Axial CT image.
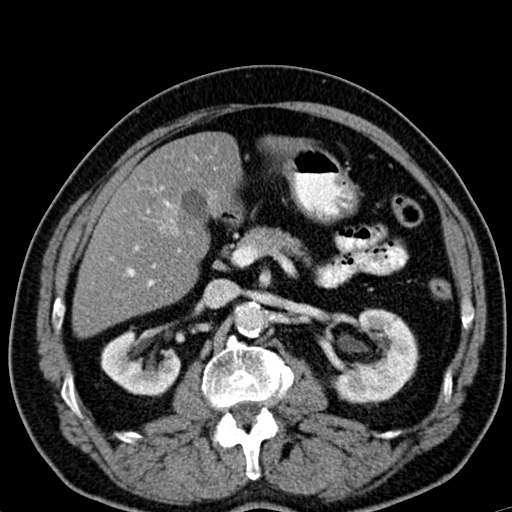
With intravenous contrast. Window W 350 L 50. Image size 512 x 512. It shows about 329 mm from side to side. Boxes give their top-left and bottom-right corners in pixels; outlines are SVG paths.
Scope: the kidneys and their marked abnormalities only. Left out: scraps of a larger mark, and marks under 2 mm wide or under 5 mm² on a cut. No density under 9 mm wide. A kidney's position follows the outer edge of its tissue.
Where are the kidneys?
Right kidney tissue: outline M128 332H132L136 335L134 343L128 347L126 353V357L129 362L135 364L138 363L141 367L145 368L148 371H156L162 367V364L168 355H173L180 360V371L177 374V378L166 391L161 393L139 394L125 390L123 386L110 376L102 367L101 357L105 348L111 342Z; the slice crosses its interpolar region. Left kidney tissue: outline M368 310H381L394 314L396 316L394 319L395 320H396L397 318L407 326L413 334L414 343L417 347V361L412 374L406 381L407 383H405L393 395L387 397L382 401L373 400L366 402H354L346 399L339 394L332 386L334 379L350 375L356 371L359 366H367L380 362L387 357L390 350L389 340L386 337L377 335L374 333L376 331L375 330H364L367 329L368 328L361 327V318L365 311Z, at the level of its interpolar region.
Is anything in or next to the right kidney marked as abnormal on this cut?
No. The right kidney shows no marked abnormality here.
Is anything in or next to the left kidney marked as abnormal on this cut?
None to list on this cut.